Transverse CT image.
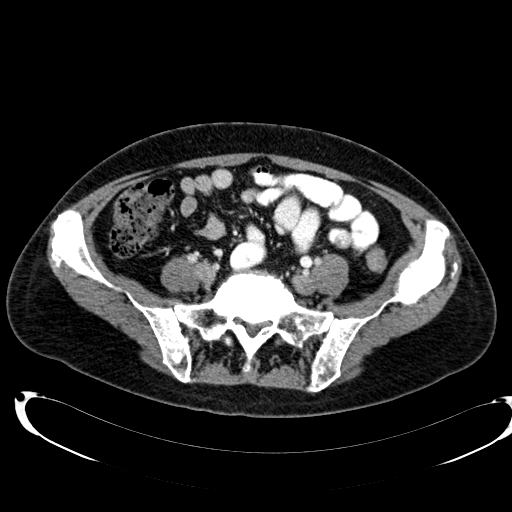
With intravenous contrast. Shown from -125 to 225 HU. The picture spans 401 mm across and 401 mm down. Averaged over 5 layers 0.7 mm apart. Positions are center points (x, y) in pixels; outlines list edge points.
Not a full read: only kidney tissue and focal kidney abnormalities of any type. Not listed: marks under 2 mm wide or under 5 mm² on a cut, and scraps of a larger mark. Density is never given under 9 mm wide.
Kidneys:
No kidney is on this slice, which lies roughly 3 cm below the level of the kidneys.